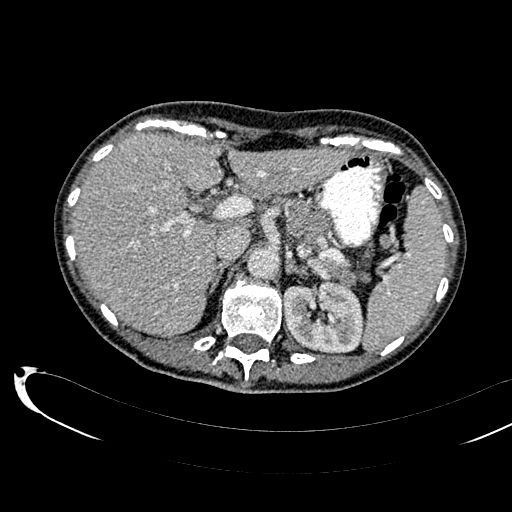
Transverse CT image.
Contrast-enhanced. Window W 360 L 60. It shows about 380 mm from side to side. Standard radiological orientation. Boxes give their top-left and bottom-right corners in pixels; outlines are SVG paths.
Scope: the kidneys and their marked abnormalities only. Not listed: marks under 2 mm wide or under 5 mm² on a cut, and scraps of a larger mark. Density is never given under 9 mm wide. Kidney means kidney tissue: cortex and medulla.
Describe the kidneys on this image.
No right kidney on this image. Left kidney tissue: outline M322 283L341 284L342 286L349 288L356 296L358 302L360 303L364 327L362 328L360 345L352 352L331 353L306 348L305 346L300 345L295 340L294 336L292 335L288 326L286 325L284 310V292L287 288L298 286L310 288L313 291L312 309L309 304L307 309V314V315L309 313L310 320L312 322H319L324 326L330 324L331 320L329 314L322 309L317 296L319 287Z.
No abnormality is recorded in the left kidney on this cut.